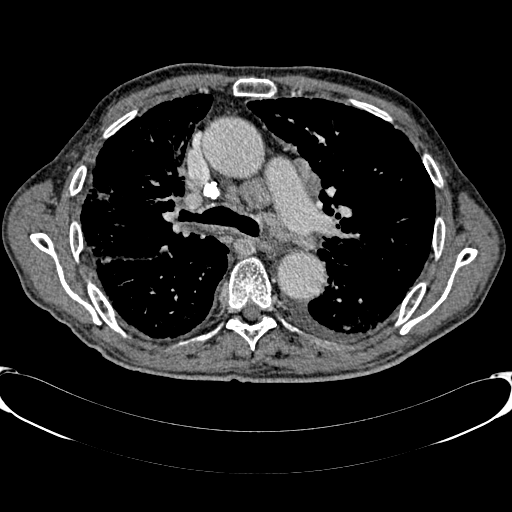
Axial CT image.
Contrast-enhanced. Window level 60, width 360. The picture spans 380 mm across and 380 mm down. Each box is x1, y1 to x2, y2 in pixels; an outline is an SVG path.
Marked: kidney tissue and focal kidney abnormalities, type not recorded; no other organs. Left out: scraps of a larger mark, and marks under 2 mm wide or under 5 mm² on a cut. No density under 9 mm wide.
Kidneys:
No kidney is on this slice, which lies about 16 cm above the level of the kidneys.